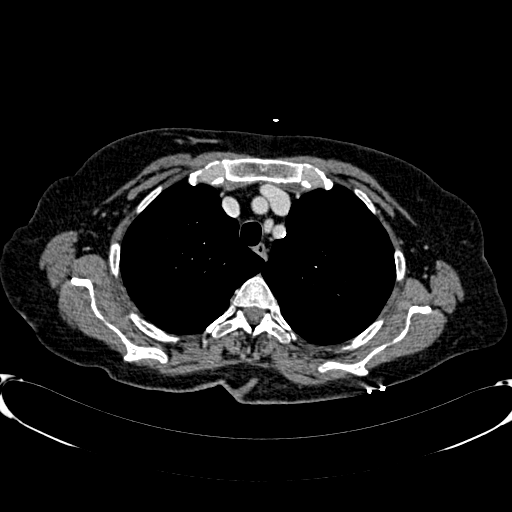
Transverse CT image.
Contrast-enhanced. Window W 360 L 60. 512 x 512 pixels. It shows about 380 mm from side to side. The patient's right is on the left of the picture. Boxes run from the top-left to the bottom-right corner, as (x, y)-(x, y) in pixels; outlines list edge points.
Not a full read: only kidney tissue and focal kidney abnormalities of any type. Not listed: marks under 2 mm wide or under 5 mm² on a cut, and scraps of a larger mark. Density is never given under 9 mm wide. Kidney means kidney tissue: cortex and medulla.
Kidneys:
This slice is about 25 cm above the level of the kidney and shows no kidney.